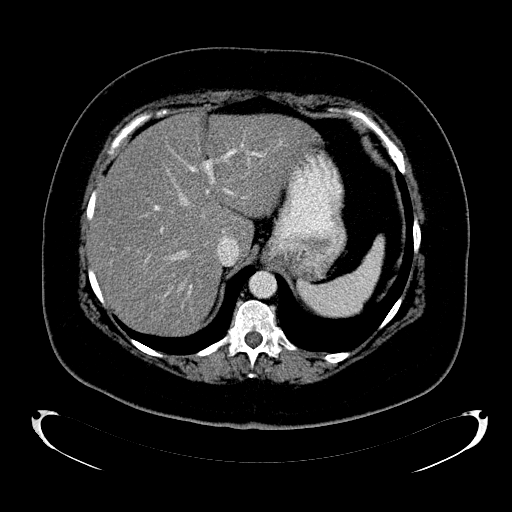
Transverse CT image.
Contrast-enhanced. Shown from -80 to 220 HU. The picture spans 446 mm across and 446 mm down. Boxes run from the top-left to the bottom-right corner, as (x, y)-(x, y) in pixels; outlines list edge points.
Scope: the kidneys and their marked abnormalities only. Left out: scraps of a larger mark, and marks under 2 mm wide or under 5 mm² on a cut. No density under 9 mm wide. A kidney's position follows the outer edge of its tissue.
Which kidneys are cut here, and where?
The slice lies above the level of the kidneys, by about 4 cm; no kidney tissue is cut.
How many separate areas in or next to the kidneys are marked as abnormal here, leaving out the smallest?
None.